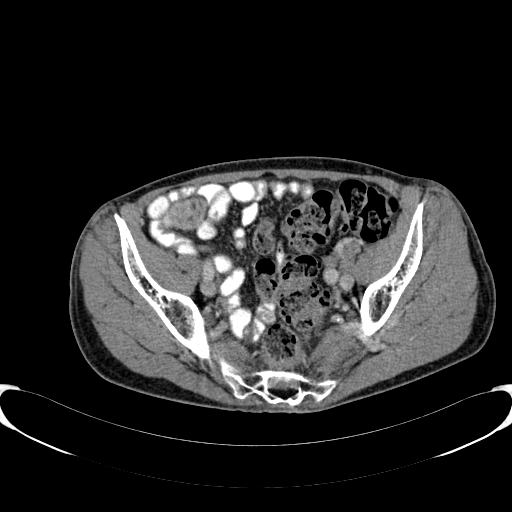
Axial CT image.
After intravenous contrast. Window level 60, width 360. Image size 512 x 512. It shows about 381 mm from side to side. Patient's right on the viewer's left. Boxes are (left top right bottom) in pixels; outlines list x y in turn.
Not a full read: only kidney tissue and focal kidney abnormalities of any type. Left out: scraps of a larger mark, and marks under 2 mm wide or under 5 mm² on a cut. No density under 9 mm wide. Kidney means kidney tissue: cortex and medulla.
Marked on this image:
This slice is roughly 8 cm below the level of the kidneys and shows no kidney.